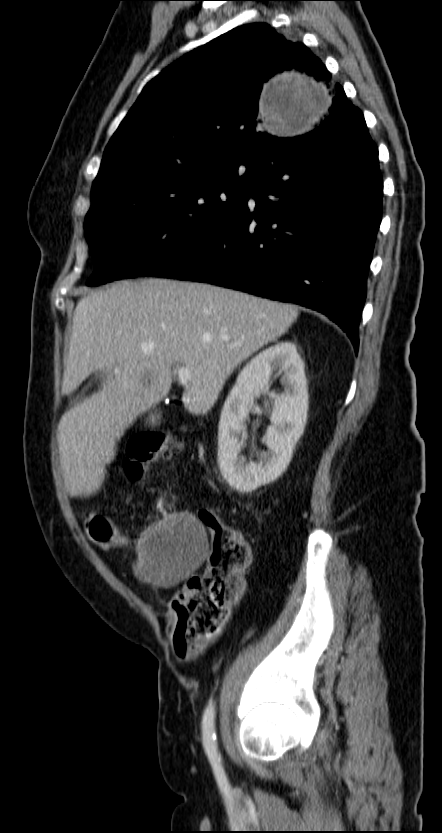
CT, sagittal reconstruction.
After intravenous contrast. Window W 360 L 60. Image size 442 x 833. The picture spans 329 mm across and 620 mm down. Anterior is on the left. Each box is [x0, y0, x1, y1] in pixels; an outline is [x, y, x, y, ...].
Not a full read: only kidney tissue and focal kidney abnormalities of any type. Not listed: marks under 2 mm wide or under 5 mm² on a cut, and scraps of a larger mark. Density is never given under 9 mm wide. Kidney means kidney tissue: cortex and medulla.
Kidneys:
Right kidney tissue: outline [281, 341, 289, 341, 296, 346, 296, 349, 304, 365, 304, 372, 307, 377, 308, 396, 306, 423, 304, 426, 303, 433, 291, 457, 290, 463, 283, 474, 274, 482, 262, 486, 254, 492, 239, 493, 226, 483, 221, 475, 218, 464, 218, 425, 220, 422, 221, 412, 224, 408, 226, 398, 236, 383, 237, 377, 239, 376, 245, 366, 260, 353].
No focal abnormality is recorded in the right kidney on this cut.